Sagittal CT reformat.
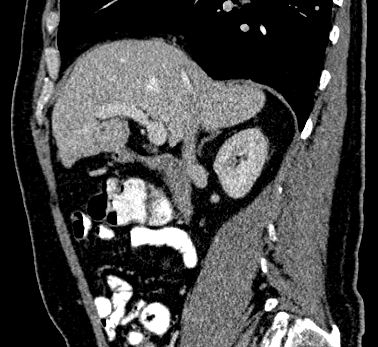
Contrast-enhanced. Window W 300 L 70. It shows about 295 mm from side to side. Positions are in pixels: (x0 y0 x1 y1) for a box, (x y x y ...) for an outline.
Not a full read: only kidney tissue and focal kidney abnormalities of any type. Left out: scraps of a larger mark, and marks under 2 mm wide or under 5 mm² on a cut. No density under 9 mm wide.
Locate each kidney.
The right renal parenchyma is at (212 126 269 198).
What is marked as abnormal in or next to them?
No focal abnormality is recorded in the right kidney on this cut.